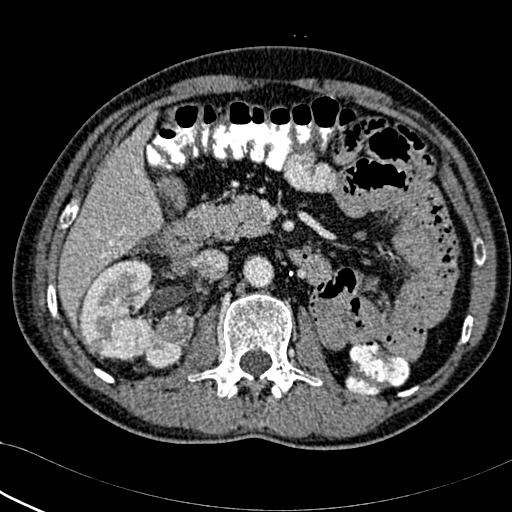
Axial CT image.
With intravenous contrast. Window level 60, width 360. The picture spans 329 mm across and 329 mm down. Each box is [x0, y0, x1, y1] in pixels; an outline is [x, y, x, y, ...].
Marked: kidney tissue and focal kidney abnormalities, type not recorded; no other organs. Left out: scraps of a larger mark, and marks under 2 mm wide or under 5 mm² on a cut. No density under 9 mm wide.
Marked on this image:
Right kidney tissue: outline [118, 262, 145, 262, 149, 267, 150, 266, 151, 279, 147, 282, 147, 286, 136, 295, 128, 298, 123, 302, 118, 307, 118, 310, 130, 323, 147, 323, 153, 330, 158, 327, 157, 334, 160, 337, 167, 339, 174, 345, 180, 345, 185, 343, 185, 348, 180, 353, 180, 355, 173, 364, 168, 366, 153, 365, 148, 361, 145, 356, 135, 356, 133, 358, 123, 360, 118, 360, 113, 356, 102, 356, 101, 352, 103, 349, 101, 343, 97, 339, 94, 339, 89, 343, 83, 334, 83, 329, 81, 327, 82, 309, 83, 302, 84, 304, 89, 288, 99, 275], cut through its mid portion. The left kidney is absent.
10 by 8 mm focal lesion of the right kidney, posterolateral part, at [87, 338, 104, 354]. 24 by 21 mm focal lesion of the right kidney, medial part, at [156, 314, 194, 346]; mean about 65 HU, hypodense to the adjacent parenchyma (125 HU).
Impression: two marked focal lesions on this image, the largest 24 by 21 mm on the right.